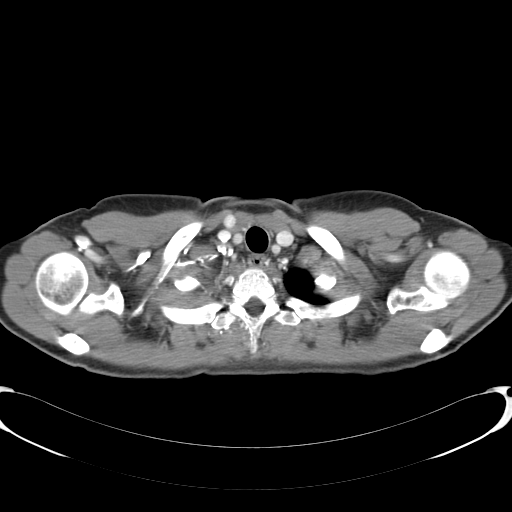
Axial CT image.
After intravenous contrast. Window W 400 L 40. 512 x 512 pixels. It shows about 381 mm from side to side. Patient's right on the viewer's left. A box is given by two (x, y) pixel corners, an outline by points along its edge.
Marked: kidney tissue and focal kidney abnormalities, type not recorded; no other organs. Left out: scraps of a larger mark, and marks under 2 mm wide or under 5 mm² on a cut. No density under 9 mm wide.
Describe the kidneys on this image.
No kidney is on this slice, which lies about 25 cm above the level of the kidneys.